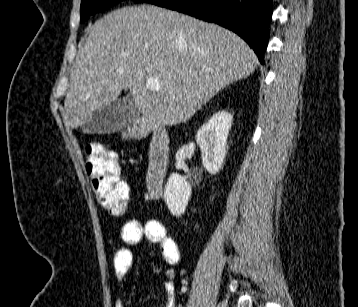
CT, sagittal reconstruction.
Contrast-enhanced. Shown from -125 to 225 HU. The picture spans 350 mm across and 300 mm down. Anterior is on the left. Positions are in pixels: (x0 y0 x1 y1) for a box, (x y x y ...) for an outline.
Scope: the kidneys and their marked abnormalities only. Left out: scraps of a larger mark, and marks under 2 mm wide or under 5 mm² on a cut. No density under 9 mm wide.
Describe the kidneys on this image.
Right kidney tissue: in two parts, outline (174 172 177 172 182 177 185 178 189 184 188 188 191 190 188 195 190 198 187 200 187 204 185 207 184 212 180 215 173 214 171 212 169 205 166 201 167 199 165 195 166 194 165 192 168 189 166 187 166 184 169 180 170 175) and outline (219 112 226 112 228 114 231 114 231 124 228 127 228 132 226 133 226 152 224 153 222 164 217 170 217 172 210 172 202 164 202 150 196 138 197 132 208 123 215 114).
No focal abnormality is marked in the right kidney on this image.